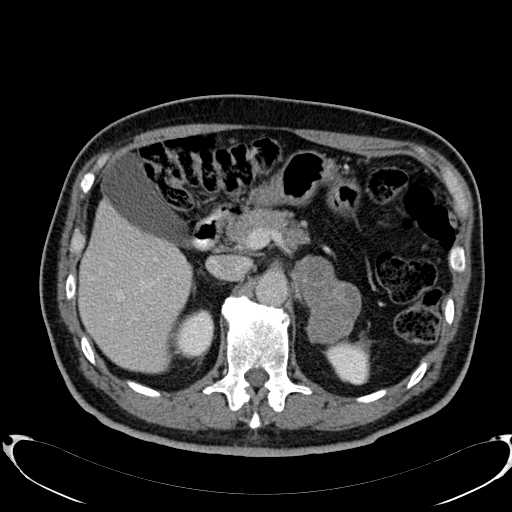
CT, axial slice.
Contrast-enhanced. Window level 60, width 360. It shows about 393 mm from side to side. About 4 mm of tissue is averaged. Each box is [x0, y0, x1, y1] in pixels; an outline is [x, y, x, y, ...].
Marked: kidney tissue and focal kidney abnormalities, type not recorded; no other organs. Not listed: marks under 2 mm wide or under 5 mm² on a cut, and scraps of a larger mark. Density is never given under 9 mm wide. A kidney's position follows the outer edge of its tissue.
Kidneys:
Right kidney tissue: [173, 309, 216, 358], cut through its upper pole. Left kidney [324, 342, 371, 386], at the level of its upper pole.
No focal abnormality is marked in either kidney on this image.